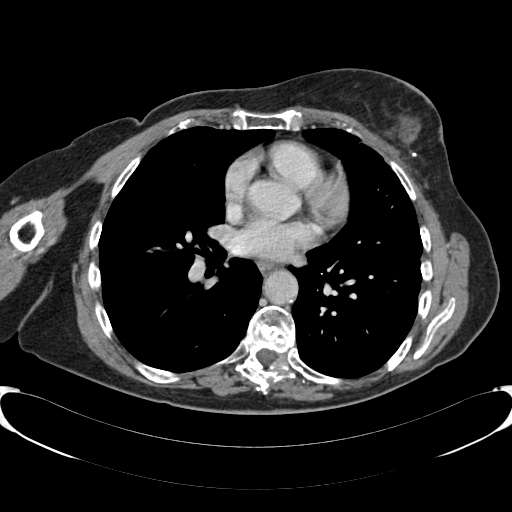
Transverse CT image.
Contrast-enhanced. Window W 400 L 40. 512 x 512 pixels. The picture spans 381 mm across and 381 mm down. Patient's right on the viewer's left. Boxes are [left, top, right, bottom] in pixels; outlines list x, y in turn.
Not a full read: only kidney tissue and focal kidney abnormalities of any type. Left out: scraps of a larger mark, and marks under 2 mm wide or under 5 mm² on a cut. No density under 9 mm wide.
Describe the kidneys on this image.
The slice lies above the level of the kidneys, by roughly 8 cm; no kidney tissue is cut.